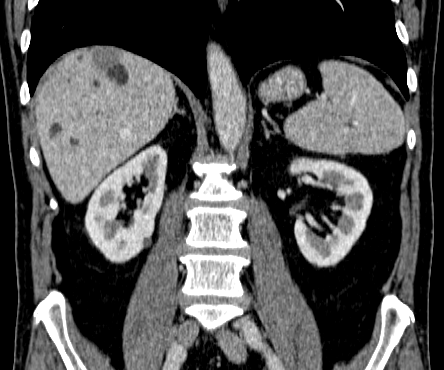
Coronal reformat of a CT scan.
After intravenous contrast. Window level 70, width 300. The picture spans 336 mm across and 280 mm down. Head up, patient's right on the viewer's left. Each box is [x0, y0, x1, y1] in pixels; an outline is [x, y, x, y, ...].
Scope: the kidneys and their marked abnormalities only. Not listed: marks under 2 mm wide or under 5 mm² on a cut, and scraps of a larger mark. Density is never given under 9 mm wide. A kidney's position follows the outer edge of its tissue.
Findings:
Right kidney tissue: [83, 143, 170, 265]. The left renal parenchyma is at [290, 158, 375, 269].
| Finding | Site and notes | Size | Density | Location |
|---|---|---|---|---|
| lesion, right kidney | only its edge is cut here | - | - | [142, 239, 153, 246] |
The left kidney shows no marked lesion here.